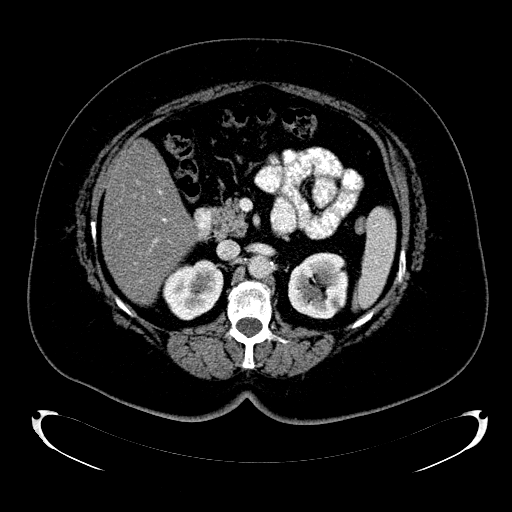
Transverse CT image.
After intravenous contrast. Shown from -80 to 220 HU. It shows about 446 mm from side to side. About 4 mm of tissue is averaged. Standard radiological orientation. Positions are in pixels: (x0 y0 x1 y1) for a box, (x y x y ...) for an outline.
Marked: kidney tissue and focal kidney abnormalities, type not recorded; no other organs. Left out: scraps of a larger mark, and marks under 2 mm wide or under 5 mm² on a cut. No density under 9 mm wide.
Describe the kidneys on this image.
Right kidney tissue: (162 259 225 322), at the level of its upper third. The left renal parenchyma is at (286 251 350 321); the slice crosses its upper third.
Focal abnormality of the left kidney, at (331 299 341 310); seen only at its margin on this cut.
The right kidney shows no marked focal abnormality here.